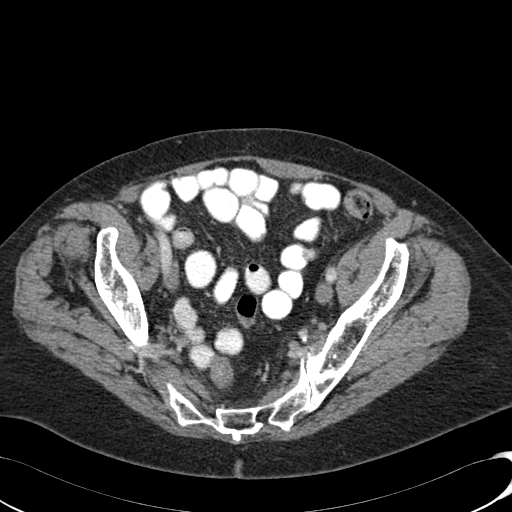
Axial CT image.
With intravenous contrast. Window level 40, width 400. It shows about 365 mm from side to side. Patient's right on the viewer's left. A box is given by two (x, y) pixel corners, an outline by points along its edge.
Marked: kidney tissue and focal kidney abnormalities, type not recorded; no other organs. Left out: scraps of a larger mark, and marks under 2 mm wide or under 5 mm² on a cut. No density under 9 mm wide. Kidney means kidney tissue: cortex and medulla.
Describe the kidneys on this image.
The slice lies below the level of the kidneys, by about 9 cm; no kidney tissue is cut.